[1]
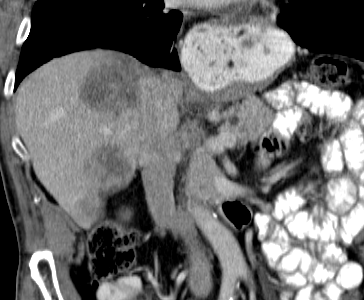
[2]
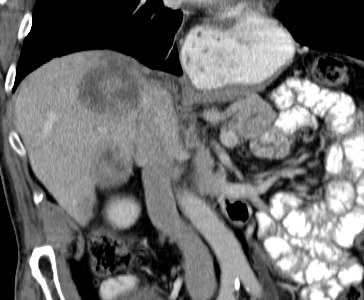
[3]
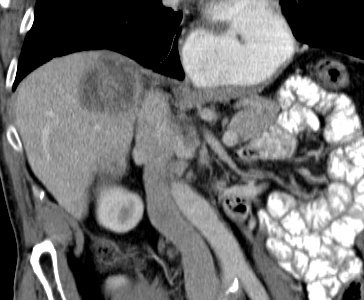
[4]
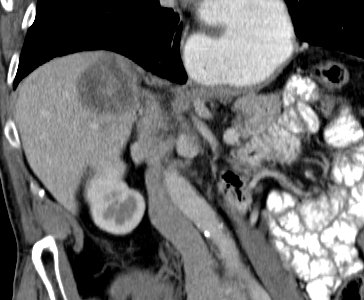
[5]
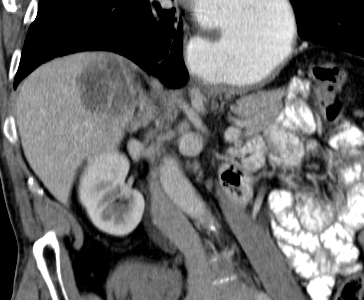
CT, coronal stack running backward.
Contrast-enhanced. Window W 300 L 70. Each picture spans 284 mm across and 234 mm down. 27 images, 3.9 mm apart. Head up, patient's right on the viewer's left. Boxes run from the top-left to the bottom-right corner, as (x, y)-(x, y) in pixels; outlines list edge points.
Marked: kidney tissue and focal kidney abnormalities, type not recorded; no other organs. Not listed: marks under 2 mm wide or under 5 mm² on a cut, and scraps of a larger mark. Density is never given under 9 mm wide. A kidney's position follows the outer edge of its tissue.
Right kidney: first seen on image 2. No abnormality is marked on images 1 to 5.
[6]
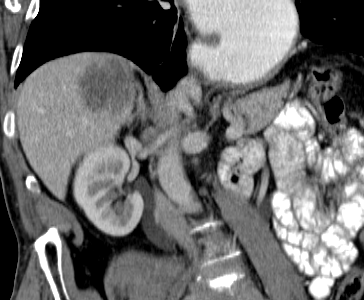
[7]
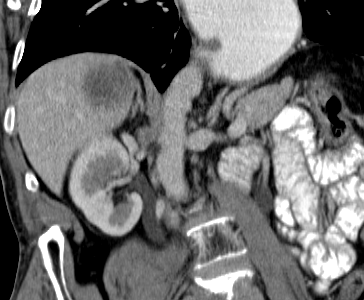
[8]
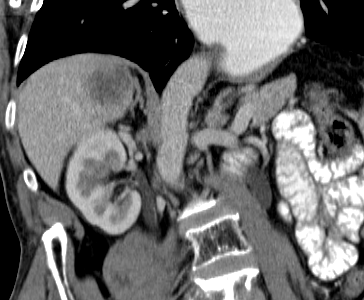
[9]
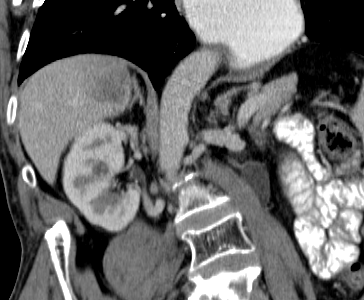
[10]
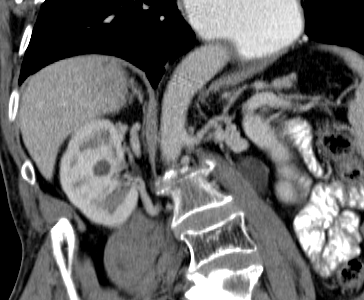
The left kidney comes into view on image 10. On image 9, right kidney (61, 122)-(142, 234). Images 6 to 10: no abnormality recorded.
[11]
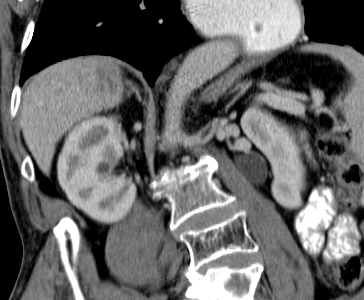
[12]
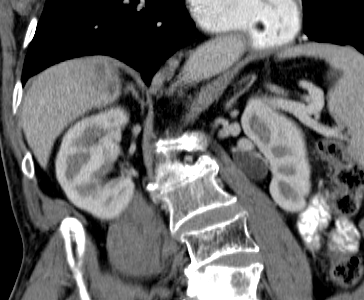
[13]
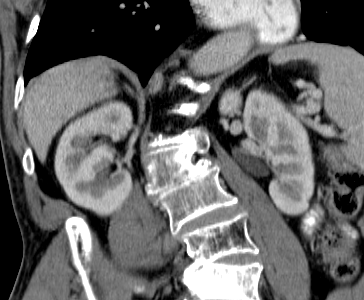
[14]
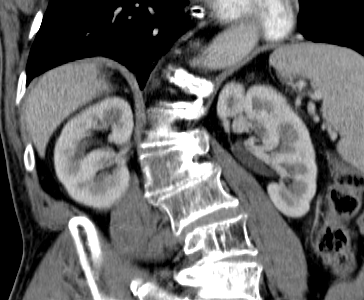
On image 14, right kidney (52, 96)-(135, 212) and left kidney (215, 81)-(319, 220). Images 11 to 14: no abnormality recorded.
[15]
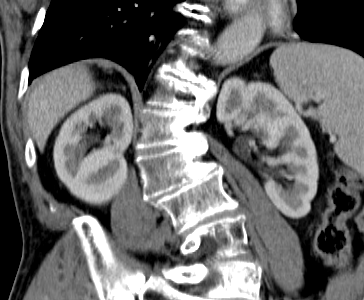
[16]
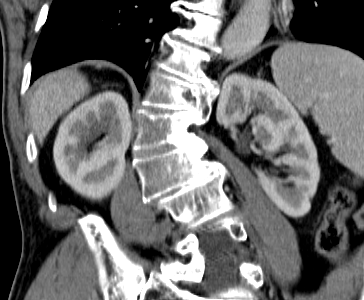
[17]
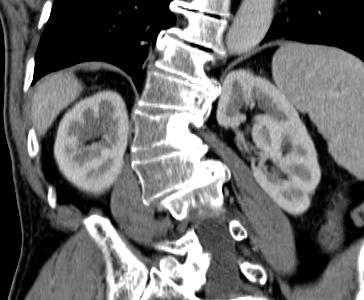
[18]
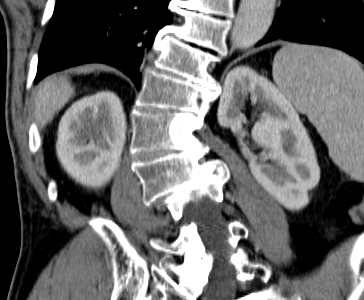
On image 18, right kidney (55, 87)-(128, 191) and left kidney (216, 64)-(322, 212). No abnormality is marked on images 15 to 18.
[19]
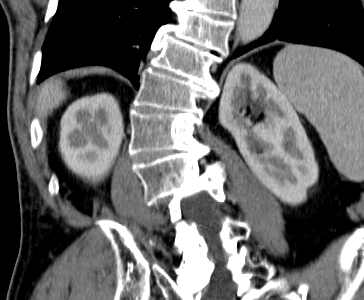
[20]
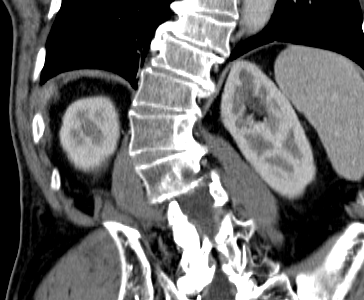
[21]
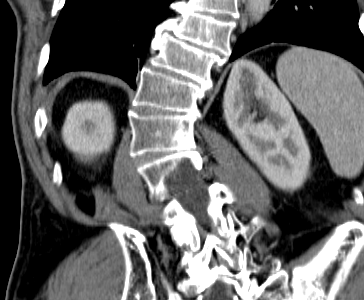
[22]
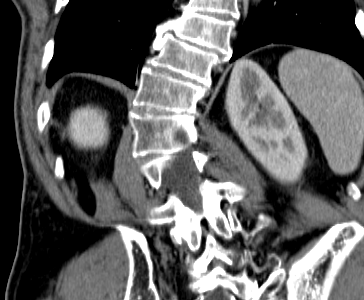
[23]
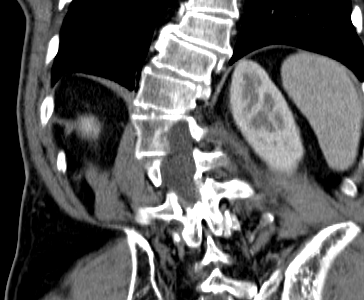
Image 21: right kidney (61, 100)-(116, 161) and left kidney (222, 57)-(313, 193). No abnormality is marked on images 19 to 23. The right kidney ends on image 23.
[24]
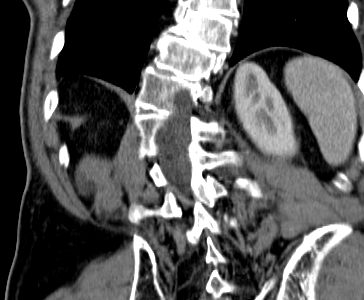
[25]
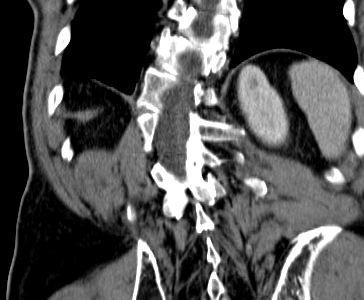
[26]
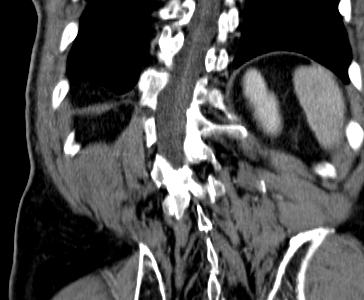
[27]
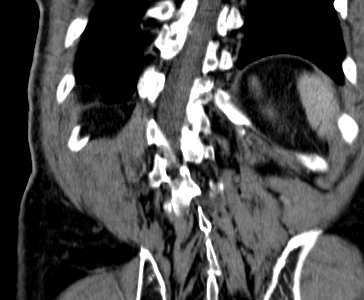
No abnormality is marked on images 24 to 27. The left kidney ends on image 26.
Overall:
Right kidney: about 13 cm long, about 220 mL of kidney tissue, no marked abnormalities.
Left kidney: about 13.5 cm long, about 220 mL of kidney tissue, no marked abnormalities.